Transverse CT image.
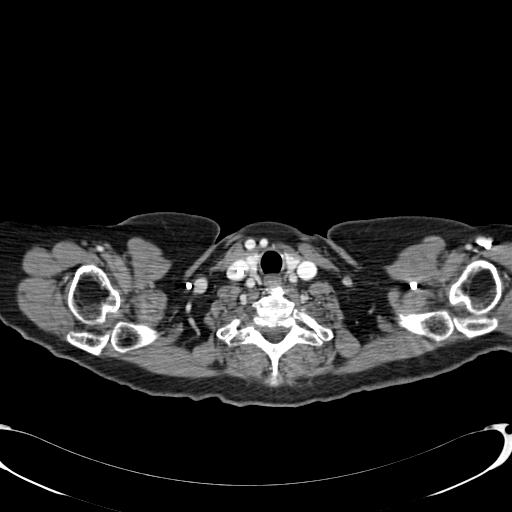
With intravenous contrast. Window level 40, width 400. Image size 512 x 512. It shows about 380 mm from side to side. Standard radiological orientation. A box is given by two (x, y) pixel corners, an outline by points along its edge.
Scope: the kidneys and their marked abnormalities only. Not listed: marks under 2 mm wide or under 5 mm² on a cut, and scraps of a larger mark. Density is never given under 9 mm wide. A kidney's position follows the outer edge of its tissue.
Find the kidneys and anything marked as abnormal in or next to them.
The slice lies above the level of the kidneys, by about 27 cm; no kidney tissue is cut.